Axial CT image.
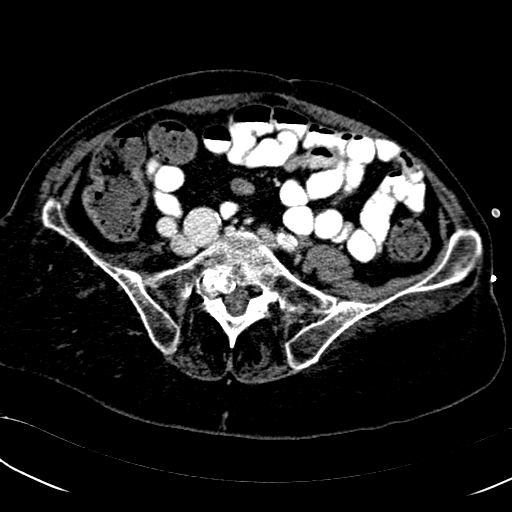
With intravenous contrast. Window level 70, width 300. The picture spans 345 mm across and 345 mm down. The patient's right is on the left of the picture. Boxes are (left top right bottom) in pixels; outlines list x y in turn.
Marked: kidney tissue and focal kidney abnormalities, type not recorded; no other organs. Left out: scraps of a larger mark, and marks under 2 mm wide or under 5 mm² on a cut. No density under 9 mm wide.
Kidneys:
The slice lies below the level of the kidney, by roughly 7 cm; no kidney tissue is cut.